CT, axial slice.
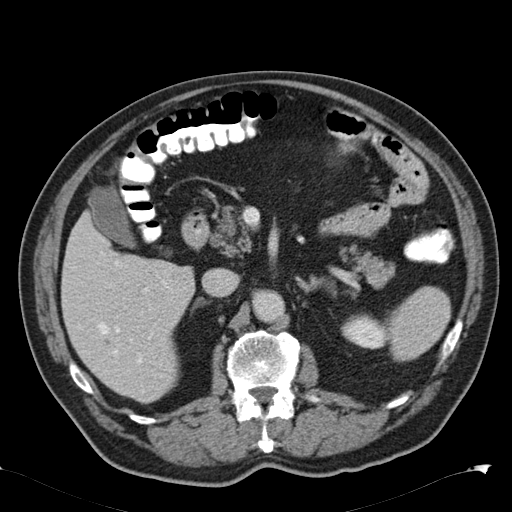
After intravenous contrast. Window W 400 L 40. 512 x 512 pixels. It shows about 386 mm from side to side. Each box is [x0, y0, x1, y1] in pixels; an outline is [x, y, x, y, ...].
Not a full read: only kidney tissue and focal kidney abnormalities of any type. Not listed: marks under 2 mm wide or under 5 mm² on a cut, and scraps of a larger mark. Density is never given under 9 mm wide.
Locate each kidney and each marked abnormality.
No right kidney on this image. Left kidney tissue: [340, 314, 388, 351]; the slice crosses its upper pole.
No focal abnormality is marked in the left kidney on this image.